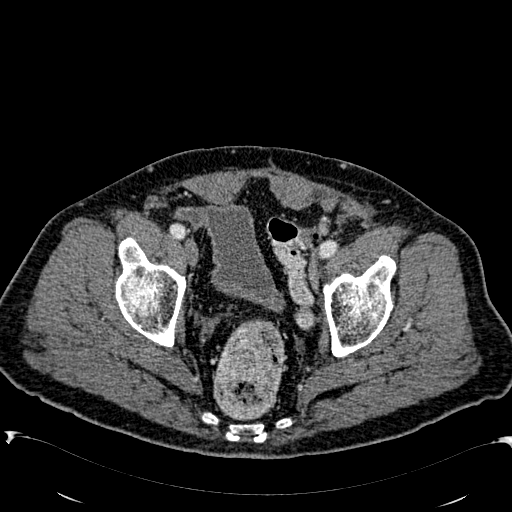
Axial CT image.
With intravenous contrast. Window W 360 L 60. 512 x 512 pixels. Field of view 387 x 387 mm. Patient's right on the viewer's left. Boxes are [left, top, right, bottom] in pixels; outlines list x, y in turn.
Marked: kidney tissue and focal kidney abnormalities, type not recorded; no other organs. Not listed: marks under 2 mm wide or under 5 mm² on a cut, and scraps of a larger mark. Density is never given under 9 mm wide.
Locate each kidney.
This slice is about 15 cm below the level of the kidneys and shows no kidney.
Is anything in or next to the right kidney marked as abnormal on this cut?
No.
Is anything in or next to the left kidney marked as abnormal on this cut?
No.